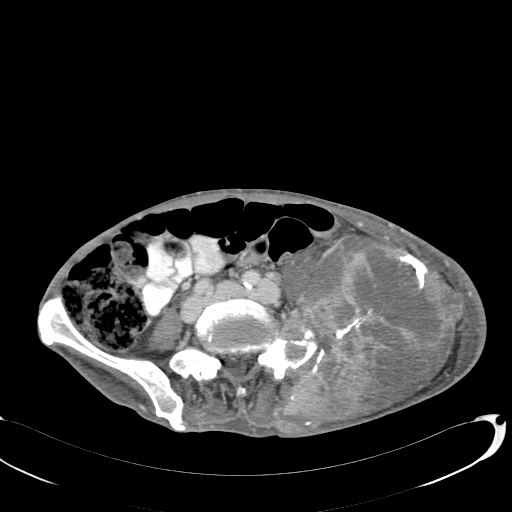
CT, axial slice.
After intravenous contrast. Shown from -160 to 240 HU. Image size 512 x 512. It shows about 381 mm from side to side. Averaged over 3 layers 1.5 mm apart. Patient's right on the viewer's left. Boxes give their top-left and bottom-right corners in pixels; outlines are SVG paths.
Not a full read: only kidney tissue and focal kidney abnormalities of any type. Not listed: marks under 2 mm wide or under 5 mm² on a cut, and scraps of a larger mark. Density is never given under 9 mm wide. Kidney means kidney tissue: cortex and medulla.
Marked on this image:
This slice is less than 3 cm below the level of the kidney and shows no kidney.